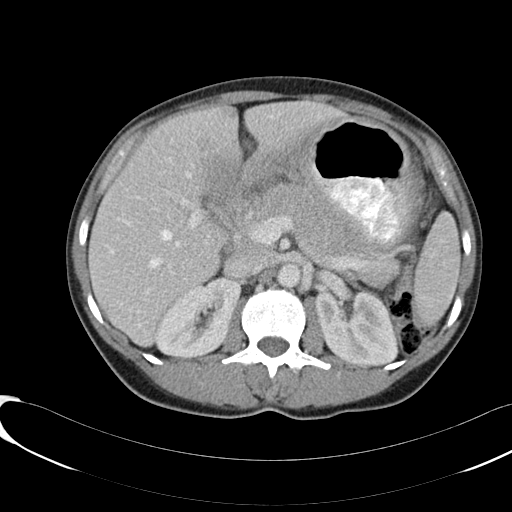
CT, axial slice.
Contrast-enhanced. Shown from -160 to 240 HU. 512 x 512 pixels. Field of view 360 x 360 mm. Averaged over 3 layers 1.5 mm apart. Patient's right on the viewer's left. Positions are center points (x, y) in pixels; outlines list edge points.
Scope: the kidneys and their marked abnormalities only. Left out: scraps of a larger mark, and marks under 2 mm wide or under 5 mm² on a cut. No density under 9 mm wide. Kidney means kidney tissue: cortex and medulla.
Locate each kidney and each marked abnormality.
Right kidney tissue: outline (223, 278) (236, 282) (240, 286) (239, 300) (238, 303) (235, 305) (235, 313) (233, 314) (233, 317) (230, 320) (228, 327) (226, 328) (226, 336) (223, 343) (215, 350) (210, 351) (205, 355) (200, 355) (197, 357) (182, 358) (176, 356) (169, 356) (162, 353) (158, 347) (158, 333) (159, 327) (161, 326) (162, 320) (164, 319) (166, 313) (186, 293) (190, 292) (193, 289) (197, 289) (201, 286) (207, 286) (213, 280). Left kidney tissue: outline (322, 293) (333, 294) (339, 300) (340, 307) (345, 317) (349, 320) (351, 319) (354, 315) (354, 296) (357, 293) (370, 293) (381, 300) (384, 303) (392, 322) (398, 346) (397, 357) (393, 361) (389, 361) (389, 363) (380, 366) (360, 366) (349, 363) (342, 358) (338, 357) (334, 353) (332, 353) (325, 342) (317, 310) (317, 297), cut through its interpolar region.
No focal abnormality is marked in either kidney on this image.